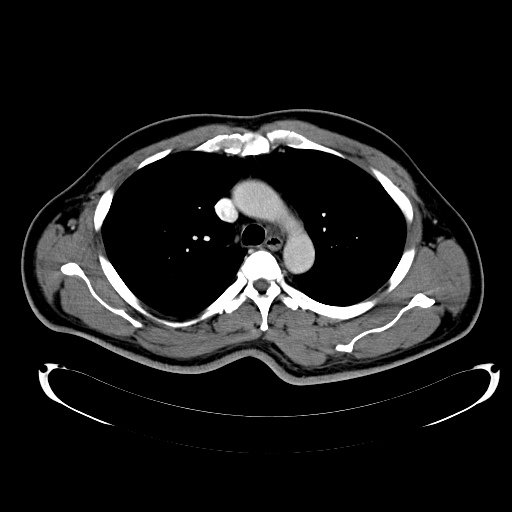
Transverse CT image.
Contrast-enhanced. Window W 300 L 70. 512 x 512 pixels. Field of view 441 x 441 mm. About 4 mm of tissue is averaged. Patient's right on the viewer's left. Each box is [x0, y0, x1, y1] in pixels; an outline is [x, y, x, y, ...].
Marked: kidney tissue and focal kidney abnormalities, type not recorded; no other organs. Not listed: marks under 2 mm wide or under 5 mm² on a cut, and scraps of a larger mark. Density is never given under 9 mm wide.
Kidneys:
No kidney is on this slice, which lies roughly 17 cm above the level of the kidneys.